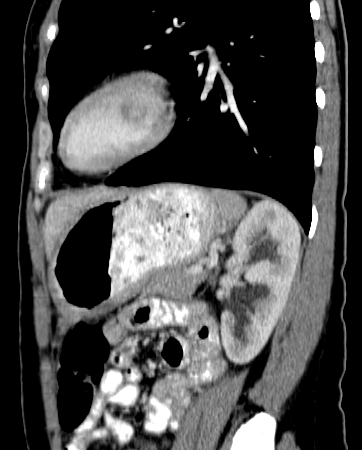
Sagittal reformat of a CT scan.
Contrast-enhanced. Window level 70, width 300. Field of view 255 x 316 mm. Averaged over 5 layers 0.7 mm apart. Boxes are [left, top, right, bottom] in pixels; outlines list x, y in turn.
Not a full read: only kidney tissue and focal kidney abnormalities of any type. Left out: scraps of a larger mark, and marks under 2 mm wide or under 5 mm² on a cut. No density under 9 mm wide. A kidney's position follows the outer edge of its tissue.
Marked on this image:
The left renal parenchyma is at [219, 198, 302, 367].